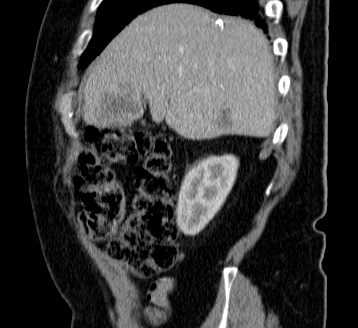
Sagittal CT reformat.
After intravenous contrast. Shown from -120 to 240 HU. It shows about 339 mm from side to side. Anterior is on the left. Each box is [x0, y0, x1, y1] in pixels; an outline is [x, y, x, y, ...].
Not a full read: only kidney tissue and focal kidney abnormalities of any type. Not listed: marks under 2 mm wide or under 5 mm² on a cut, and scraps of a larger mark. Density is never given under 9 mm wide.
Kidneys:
Right kidney tissue: outline [224, 154, 233, 155, 238, 160, 238, 168, 235, 174, 235, 179, 232, 188, 219, 211, 214, 215, 204, 229, 193, 236, 185, 235, 178, 228, 176, 223, 176, 207, 178, 193, 183, 181, 190, 169, 199, 161, 211, 155, 221, 156].
No focal abnormality is marked in the right kidney on this image.